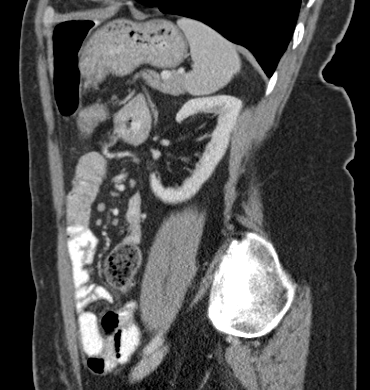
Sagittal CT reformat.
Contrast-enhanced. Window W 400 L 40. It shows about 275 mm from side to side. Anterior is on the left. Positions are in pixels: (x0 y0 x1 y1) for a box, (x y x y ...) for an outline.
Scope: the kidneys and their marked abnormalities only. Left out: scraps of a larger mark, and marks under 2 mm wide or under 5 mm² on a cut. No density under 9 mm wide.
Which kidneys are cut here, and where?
Left kidney (149 93 244 204).
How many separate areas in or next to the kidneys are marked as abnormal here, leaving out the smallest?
None.
The left kidney shows no marked focal lesion here.